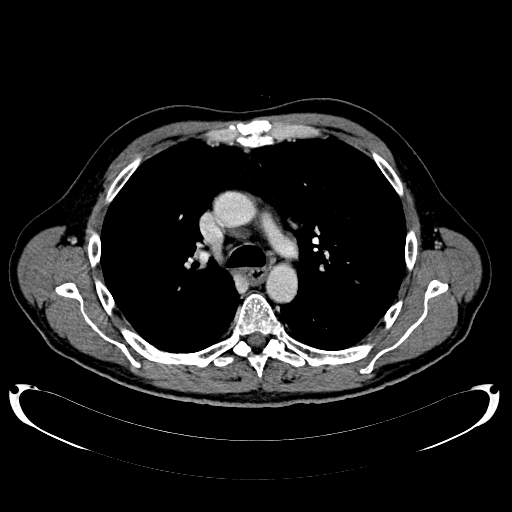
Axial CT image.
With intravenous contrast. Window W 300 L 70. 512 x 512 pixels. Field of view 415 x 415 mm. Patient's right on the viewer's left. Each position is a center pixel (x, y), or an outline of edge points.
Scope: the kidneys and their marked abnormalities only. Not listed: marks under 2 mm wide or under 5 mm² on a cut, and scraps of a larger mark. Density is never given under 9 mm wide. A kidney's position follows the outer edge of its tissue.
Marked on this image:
The slice lies above the level of the kidneys, by roughly 16 cm; no kidney tissue is cut.